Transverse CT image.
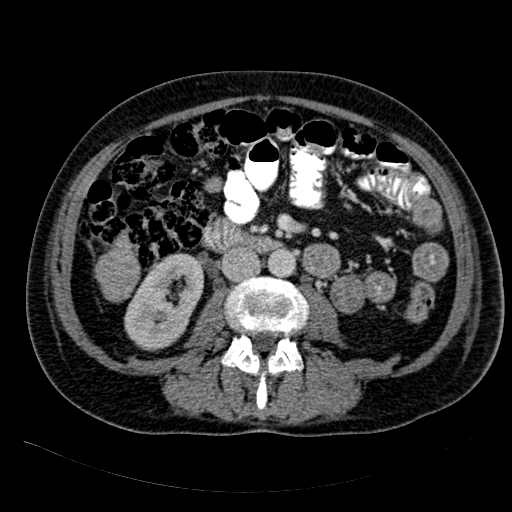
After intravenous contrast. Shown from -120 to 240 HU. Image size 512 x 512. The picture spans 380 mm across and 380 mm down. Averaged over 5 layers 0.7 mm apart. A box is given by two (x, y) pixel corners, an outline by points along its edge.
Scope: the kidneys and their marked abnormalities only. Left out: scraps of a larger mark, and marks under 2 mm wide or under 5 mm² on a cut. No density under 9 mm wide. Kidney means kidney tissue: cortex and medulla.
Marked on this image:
Right kidney tissue: outline (179, 254) (193, 256) (193, 258) (199, 262) (204, 275) (203, 292) (179, 338) (168, 346) (154, 349) (143, 349) (140, 346) (136, 345) (126, 332) (124, 321) (127, 308) (135, 297) (138, 288) (139, 289) (140, 285) (143, 284) (144, 279) (146, 279) (155, 268) (158, 268) (158, 264) (160, 266) (161, 264) (160, 263) (166, 260) (170, 255). No left kidney on this image.